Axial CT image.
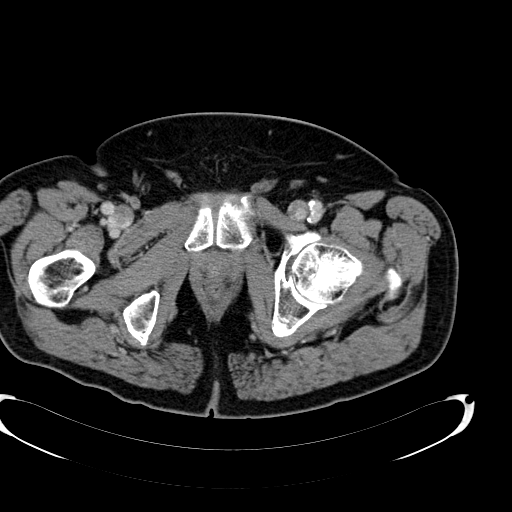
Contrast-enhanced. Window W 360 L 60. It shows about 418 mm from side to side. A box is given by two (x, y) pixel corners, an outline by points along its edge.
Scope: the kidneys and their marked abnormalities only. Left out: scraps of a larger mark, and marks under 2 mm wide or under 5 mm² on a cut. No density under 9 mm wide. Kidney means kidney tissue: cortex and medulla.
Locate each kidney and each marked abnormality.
The slice lies below the level of the kidneys, by roughly 17 cm; no kidney tissue is cut.